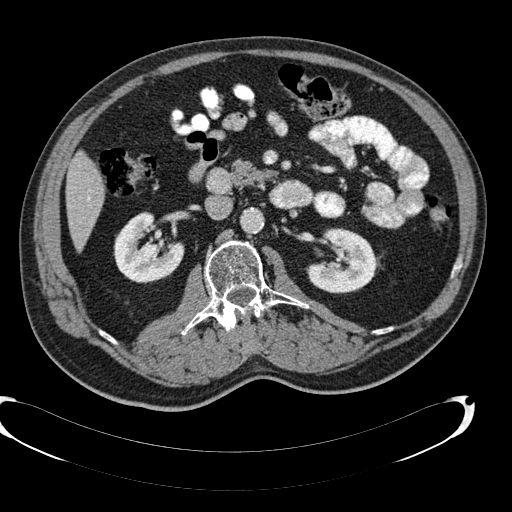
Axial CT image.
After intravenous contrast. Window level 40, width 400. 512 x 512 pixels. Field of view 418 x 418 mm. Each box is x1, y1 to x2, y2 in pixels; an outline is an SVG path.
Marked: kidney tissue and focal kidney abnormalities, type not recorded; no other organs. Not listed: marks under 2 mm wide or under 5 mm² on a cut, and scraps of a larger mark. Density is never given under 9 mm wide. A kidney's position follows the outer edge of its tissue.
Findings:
Right kidney tissue: x1=112 y1=211 x2=186 y2=284; the slice crosses its interpolar region. The left renal parenchyma is at x1=305 y1=227 x2=378 y2=295, cut through its interpolar region.
No focal abnormality is marked in either kidney on this image.